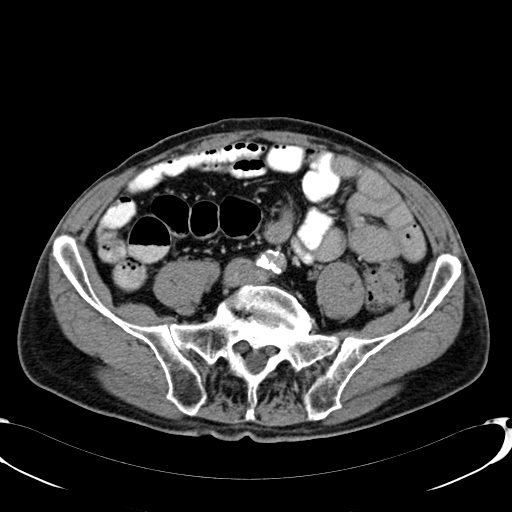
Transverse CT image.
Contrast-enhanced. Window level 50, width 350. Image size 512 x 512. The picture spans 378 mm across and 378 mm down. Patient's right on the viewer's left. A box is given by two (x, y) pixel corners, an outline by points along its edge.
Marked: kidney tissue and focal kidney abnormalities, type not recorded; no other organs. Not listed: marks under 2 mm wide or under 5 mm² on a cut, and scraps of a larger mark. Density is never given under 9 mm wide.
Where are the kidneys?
No kidney is on this slice, which lies about 3 cm below the level of the kidneys.
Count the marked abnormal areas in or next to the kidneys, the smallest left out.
None.